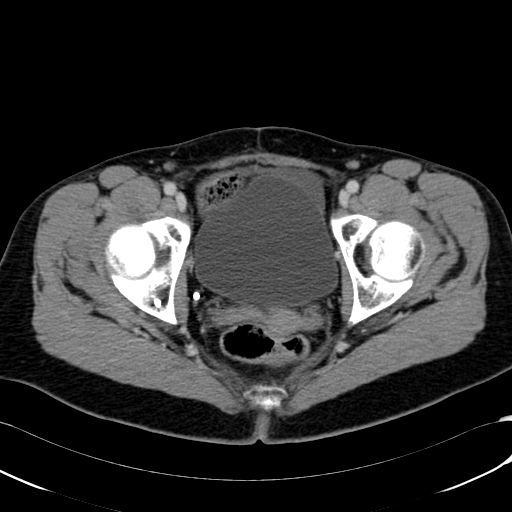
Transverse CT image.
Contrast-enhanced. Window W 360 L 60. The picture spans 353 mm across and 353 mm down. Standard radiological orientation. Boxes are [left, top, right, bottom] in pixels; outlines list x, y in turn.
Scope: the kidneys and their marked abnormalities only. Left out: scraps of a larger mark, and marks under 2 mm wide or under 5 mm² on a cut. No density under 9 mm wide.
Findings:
This slice is roughly 16 cm below the level of the kidneys and shows no kidney.